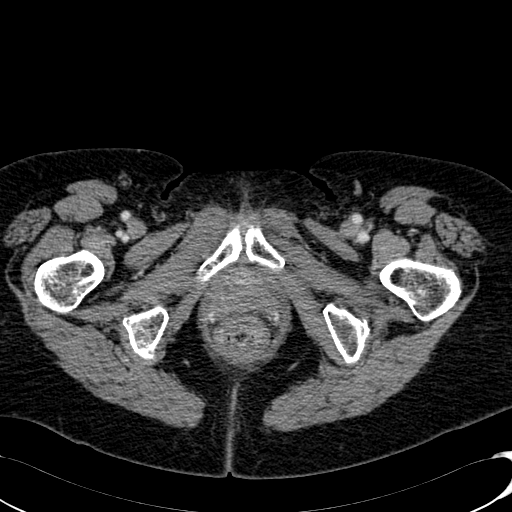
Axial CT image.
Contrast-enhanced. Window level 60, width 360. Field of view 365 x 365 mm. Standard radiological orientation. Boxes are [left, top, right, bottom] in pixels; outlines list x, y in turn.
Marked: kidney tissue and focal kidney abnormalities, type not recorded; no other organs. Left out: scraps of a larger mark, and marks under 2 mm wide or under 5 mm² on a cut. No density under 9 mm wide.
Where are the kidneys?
This slice is about 17 cm below the level of the kidneys and shows no kidney.
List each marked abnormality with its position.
None.